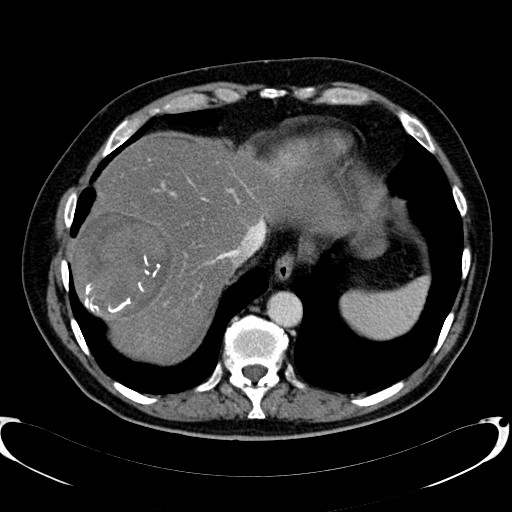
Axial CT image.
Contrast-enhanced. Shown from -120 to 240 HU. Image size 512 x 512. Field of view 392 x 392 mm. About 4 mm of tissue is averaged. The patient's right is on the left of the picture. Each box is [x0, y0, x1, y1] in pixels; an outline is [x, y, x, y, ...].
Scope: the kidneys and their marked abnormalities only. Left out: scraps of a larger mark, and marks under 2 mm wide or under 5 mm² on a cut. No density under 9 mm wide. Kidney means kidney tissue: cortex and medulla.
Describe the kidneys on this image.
This slice is roughly 5 cm above the level of the kidneys and shows no kidney.